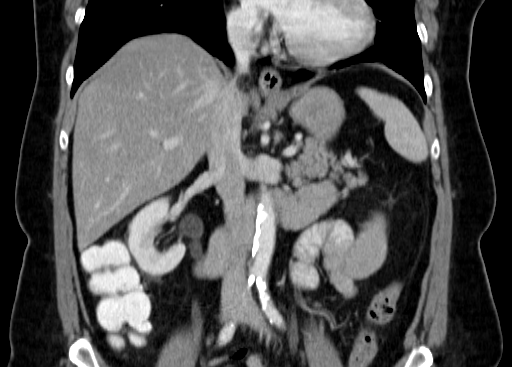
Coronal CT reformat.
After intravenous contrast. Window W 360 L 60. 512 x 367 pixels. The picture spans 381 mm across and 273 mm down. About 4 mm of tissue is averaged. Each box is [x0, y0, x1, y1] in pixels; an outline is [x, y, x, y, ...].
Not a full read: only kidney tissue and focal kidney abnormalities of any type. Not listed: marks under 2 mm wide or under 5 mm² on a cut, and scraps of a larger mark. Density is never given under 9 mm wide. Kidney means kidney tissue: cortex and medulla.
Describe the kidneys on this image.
Right kidney tissue: outline [158, 199, 167, 199, 168, 213, 155, 239, 156, 251, 159, 254, 165, 254, 177, 242, 183, 242, 186, 246, 186, 253, 175, 268, 166, 274, 153, 277, 139, 268, 138, 262, 134, 258, 129, 247, 129, 235, 130, 226, 137, 214, 151, 202]. The left kidney is not seen on this cut.
No abnormality is recorded in the right kidney on this cut.